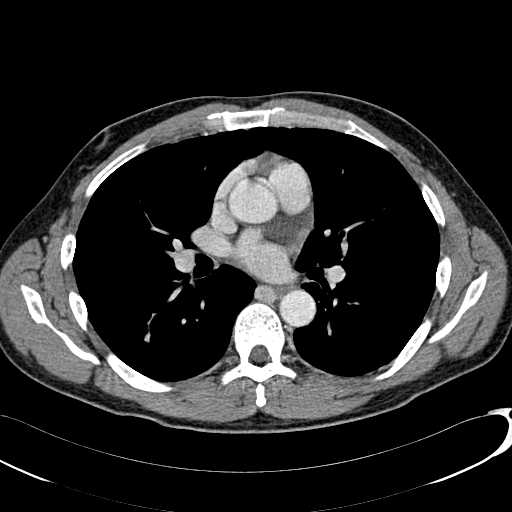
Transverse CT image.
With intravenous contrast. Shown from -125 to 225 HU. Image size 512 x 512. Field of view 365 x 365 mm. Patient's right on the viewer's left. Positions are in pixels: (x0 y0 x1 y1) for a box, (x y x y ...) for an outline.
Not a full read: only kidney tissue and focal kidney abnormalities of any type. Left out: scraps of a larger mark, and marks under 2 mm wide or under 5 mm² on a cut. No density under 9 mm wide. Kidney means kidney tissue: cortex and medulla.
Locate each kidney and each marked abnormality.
No kidney is on this slice, which lies about 15 cm above the level of the kidneys.